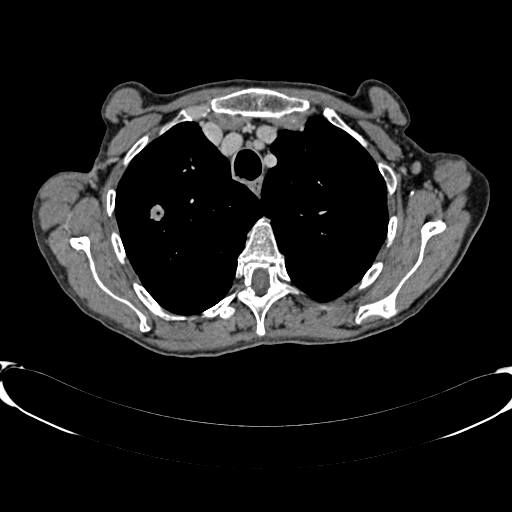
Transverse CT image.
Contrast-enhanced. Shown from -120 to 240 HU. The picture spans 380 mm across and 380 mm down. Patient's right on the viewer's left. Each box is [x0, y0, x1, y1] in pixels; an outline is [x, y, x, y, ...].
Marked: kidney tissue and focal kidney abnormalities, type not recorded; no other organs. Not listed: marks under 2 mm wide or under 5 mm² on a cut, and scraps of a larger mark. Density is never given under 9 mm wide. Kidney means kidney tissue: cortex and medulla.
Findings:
The slice lies above the level of the kidneys, by roughly 18 cm; no kidney tissue is cut.